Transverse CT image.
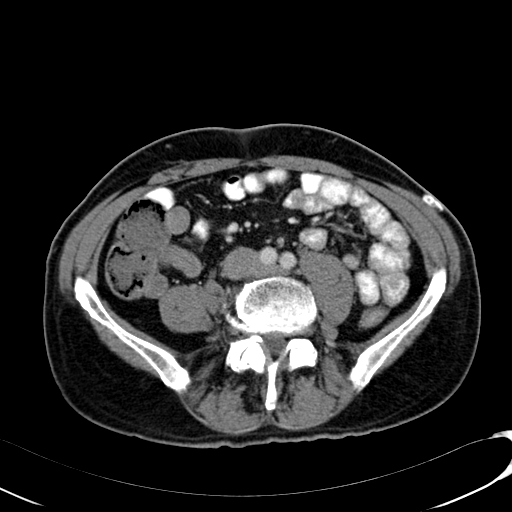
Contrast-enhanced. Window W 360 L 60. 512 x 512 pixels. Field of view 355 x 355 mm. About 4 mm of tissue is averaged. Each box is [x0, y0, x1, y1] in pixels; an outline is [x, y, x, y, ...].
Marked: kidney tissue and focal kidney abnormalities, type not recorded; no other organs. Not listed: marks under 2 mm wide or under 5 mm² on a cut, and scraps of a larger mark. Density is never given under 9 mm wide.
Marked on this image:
No kidney is on this slice, which lies roughly 3 cm below the level of the kidneys.